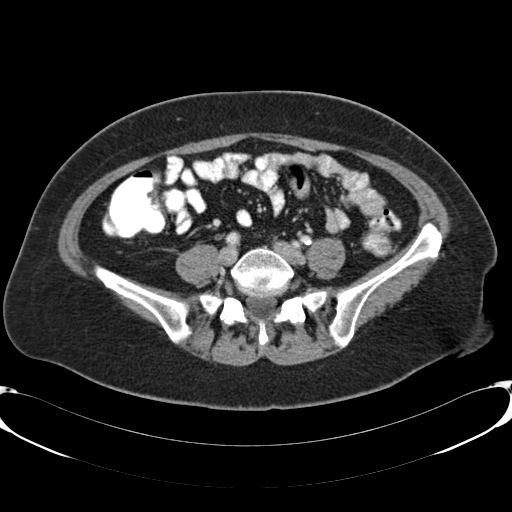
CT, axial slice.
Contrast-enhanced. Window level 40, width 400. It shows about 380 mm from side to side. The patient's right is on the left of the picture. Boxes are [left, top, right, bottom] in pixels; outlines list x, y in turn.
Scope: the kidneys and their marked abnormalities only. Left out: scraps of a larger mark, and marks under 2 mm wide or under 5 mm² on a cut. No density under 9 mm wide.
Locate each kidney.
The slice lies below the level of the kidney, by about 3 cm; no kidney tissue is cut.
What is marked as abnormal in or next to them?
None.